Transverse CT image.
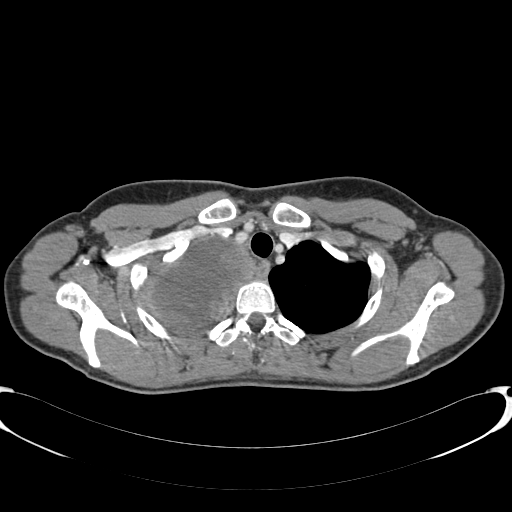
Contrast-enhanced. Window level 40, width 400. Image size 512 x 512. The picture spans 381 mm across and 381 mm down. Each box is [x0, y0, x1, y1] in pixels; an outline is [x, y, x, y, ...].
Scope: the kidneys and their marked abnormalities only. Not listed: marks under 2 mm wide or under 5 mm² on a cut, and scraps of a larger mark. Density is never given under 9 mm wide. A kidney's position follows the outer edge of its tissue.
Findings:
The slice lies above the level of the kidneys, by about 23 cm; no kidney tissue is cut.